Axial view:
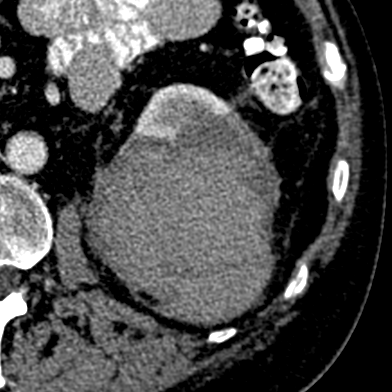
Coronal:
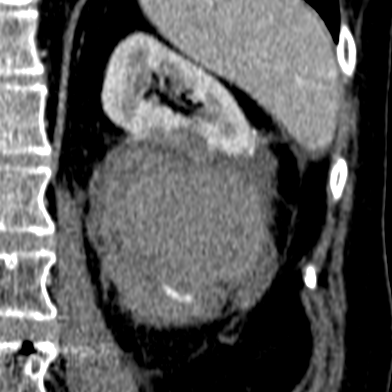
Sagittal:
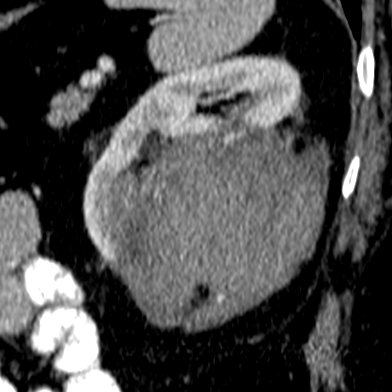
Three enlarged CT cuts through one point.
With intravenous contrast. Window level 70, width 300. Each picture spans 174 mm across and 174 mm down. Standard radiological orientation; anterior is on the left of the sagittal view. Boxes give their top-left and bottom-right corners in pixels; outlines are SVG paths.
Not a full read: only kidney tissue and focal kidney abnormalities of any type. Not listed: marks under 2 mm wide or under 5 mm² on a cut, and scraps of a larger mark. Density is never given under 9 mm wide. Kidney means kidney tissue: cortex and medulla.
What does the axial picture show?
Left kidney tissue: outline M167 86L200 87L218 96L221 100H224L230 104L237 113L218 114L215 116H196L183 127L181 131V139L179 143L175 145H171L166 140L159 138L157 136L136 132V122L145 110V106L152 99L158 89Z.
- Abnormality of the left kidney, 96 mm, outline M217 114H238L242 118L244 124L251 129L257 136L260 141L261 148L271 158L277 169L278 200L276 198L275 206L273 207L272 203L270 205L269 208V250L271 253V258L273 260V276L262 287V292L259 301L255 305V307L246 314L238 316L228 321L217 323L215 325H189L182 320H173L168 318V315L158 308L159 306L157 305L160 301V300L152 293L148 291H130L118 279L115 273V269L104 262L102 263V258L91 243L90 208L91 203L93 201V194L95 192V178L97 174L120 153V151L129 140V138L134 133L140 132L143 134H152L154 136H158L160 138L167 140L172 145H174L179 142L181 138V130L189 120L195 116H214Z; attenuation near 60 HU, lower than the kidney tissue beside it (about 100 HU).
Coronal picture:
Left kidney tissue: outline M134 32H145L149 34L164 45L170 47L175 52L180 53L186 59H189L194 65L199 66L204 72L209 73L213 76L224 87L240 107L246 117L250 129L254 133L264 138V145L262 147L252 148L251 149L253 153L251 154H230L228 151L220 150L216 147H212L209 144H205L200 136L201 129L199 127H168L163 130L155 131L147 137H133L129 134L124 133L112 118L107 114L104 108V79L106 68L110 62L115 47L123 39H125Z.
Abnormality of the left kidney, 95 mm, outline M166 127H200V135L205 143L210 144L213 147H218L221 150L230 151L231 154H249L253 152L251 148L263 147L274 162V172L276 181L269 200L270 239L275 248L274 275L271 278L270 282L262 290L261 295L256 298V302L251 306H236V301L234 299H230L219 309V312L216 316L196 323H189L185 325H155L139 322L130 309L115 292L116 288L113 284L105 280V265L98 253L97 245L92 238L90 232L91 188L95 174L99 170L100 166L102 164H105L113 155L123 137H146L154 131L162 130Z.
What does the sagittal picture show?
Left kidney tissue: outline M246 56H265L282 58L286 60L298 73V97L293 116L286 121L285 126L283 127H209L206 130L189 135L183 140H166L160 144H155L153 145L158 148L159 156L152 165L155 170L147 177V179L152 182L151 187L154 190V193L149 194L143 198H125L112 206L119 219L120 226L119 228L112 229L109 233V236L113 239L111 243L116 246V251L114 253L117 258L114 262H103L100 259L89 232L85 218L84 196L86 184L90 177L91 171L100 155L109 145L114 131L137 102L167 76H173L178 73L193 72L222 60L244 58Z.
- 109 mm abnormality of the left kidney, outline M208 127H293L294 130L289 132V135L292 138L293 147L296 150H301L308 144L321 145L323 149V156L327 161L325 220L321 227L319 236L316 240V244L307 261L283 285L280 286L269 296H267L261 302L255 306L250 307L245 312L236 313L224 322L206 329L182 330L177 327L164 329L151 322L150 319L140 311L138 301L134 298L121 280L106 265L107 262H113L117 257L114 254L116 250V247L111 244L113 240L109 237V232L112 228H117L120 226L119 220L115 211L111 206L124 198H142L148 194H156L158 193L151 189L150 185L153 183L147 180V176L155 169L153 166L156 158L159 155L158 149L153 146L154 144H159L165 140H182L188 135L204 130Z.
The abnormality at x1=88 y1=112 x2=280 y2=327 (axial), x1=88 y1=125 x2=278 y2=327 (coronal) and x1=104 y1=125 x2=329 y2=332 (sagittal) is one and the same: left kidney, transverse 83 mm, AP 98 mm, craniocaudal 90 mm.